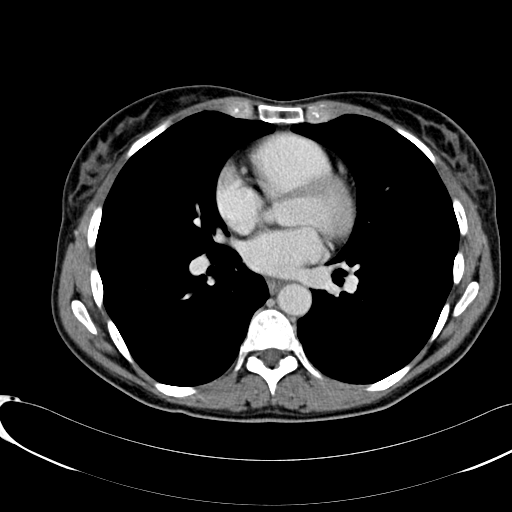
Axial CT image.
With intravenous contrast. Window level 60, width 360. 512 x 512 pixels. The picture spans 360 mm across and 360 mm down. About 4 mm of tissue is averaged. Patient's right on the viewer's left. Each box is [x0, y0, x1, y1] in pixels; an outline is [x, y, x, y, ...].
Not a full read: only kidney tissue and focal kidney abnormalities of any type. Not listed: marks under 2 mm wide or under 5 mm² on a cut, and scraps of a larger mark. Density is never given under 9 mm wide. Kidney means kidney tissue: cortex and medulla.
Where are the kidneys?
The slice lies above the level of the kidneys, by roughly 9 cm; no kidney tissue is cut.
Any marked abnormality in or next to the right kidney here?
No.
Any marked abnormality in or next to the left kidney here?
No.